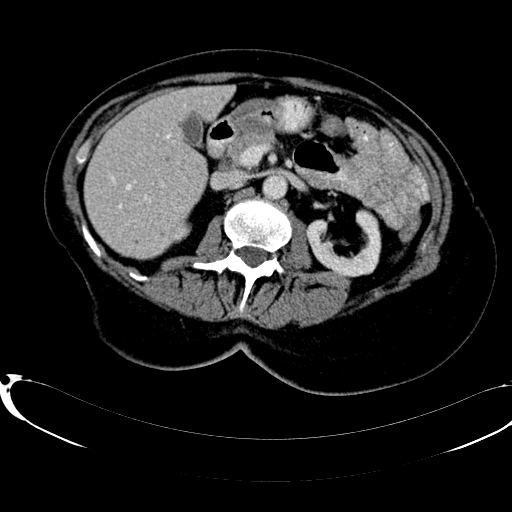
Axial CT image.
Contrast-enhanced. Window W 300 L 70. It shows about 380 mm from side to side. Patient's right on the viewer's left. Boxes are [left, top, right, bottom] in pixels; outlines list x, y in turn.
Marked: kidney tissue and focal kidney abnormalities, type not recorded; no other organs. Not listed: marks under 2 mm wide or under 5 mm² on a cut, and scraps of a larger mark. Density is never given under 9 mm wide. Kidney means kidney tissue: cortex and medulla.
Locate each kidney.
Right kidney tissue: outline [188, 224, 191, 225, 189, 236, 184, 238, 182, 241, 175, 241, 174, 240, 175, 233, 178, 231, 179, 228, 181, 228, 183, 225], cut through its upper third. Left kidney tissue: outline [360, 210, 365, 210, 366, 212, 371, 213, 376, 218, 377, 223, 379, 224, 381, 237, 379, 263, 377, 264, 376, 268, 373, 270, 371, 274, 357, 276, 356, 278, 349, 278, 348, 276, 340, 275, 337, 272, 333, 271, 332, 269, 327, 268, 315, 257, 313, 249, 310, 245, 309, 237, 307, 236, 307, 228, 309, 227, 311, 222, 318, 220, 325, 221, 327, 224, 327, 229, 325, 234, 323, 235, 323, 239, 326, 241, 331, 241, 333, 243, 334, 251, 339, 256, 355, 256, 361, 251, 361, 249, 366, 244, 366, 235, 364, 230, 358, 225, 356, 220, 357, 213].
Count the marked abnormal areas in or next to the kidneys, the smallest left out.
None.
No focal abnormality is marked in either kidney on this image.